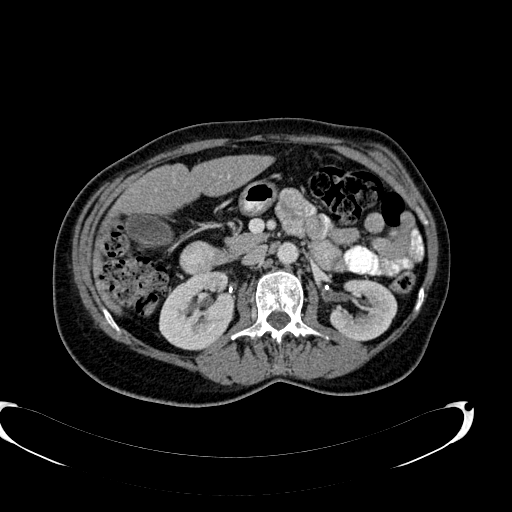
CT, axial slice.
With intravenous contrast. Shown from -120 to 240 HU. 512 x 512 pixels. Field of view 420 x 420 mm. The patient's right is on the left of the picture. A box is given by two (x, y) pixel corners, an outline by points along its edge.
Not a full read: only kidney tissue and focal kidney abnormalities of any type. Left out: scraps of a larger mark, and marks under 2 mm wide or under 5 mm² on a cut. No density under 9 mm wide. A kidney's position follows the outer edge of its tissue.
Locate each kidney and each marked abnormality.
The right renal parenchyma is at (157, 270)-(235, 352). Left kidney tissue: (328, 277)-(400, 343); the slice crosses its interpolar region.
No focal abnormality is marked in either kidney on this image.